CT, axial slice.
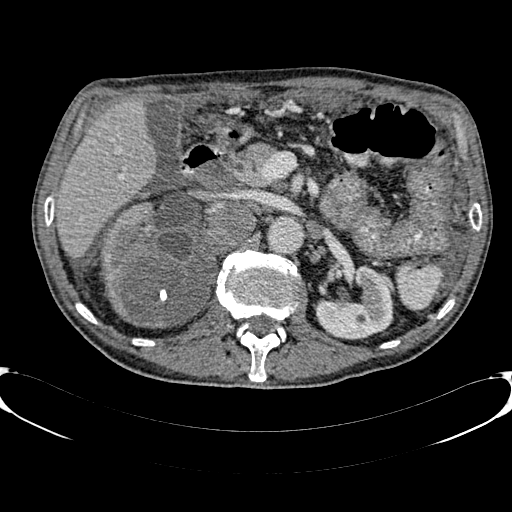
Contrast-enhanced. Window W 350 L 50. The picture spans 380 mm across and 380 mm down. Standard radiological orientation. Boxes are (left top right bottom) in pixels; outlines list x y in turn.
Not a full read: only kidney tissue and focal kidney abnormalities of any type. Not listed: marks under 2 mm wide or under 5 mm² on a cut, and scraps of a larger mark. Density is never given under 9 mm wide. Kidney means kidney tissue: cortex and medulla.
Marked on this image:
Right kidney tissue: outline (140 202 150 202 152 204 151 217 143 225 141 232 134 228 126 228 117 236 113 245 112 264 117 278 121 300 125 310 134 319 138 321 148 323 159 321 166 327 164 328 139 327 126 322 115 310 110 300 106 281 104 286 103 269 101 262 101 248 102 243 104 242 105 234 108 232 110 226 122 212 130 206). Left kidney tissue: outline (360 267 369 267 375 269 387 280 389 289 391 290 391 297 393 303 391 325 388 329 381 331 380 333 374 334 371 337 362 338 361 340 348 340 347 338 334 337 333 335 327 333 319 323 315 306 318 304 319 300 333 300 335 303 341 306 343 306 346 303 363 303 364 292 362 291 362 288 358 286 356 281 354 279 356 278 357 269), cut through its middle third.
The right kidney has a focal lesion of 83 x 80 mm, outline (125 228 137 229 181 259 184 259 190 253 198 237 210 242 215 247 217 254 217 268 212 282 212 288 209 299 202 309 192 317 171 326 163 325 158 321 151 323 137 321 133 319 125 311 121 301 119 287 112 265 114 240 117 235); about 35 HU inside, darker than the nearby kidney tissue (about 65 HU), with spots above 300 HU.
No focal abnormality is marked in the left kidney on this image.